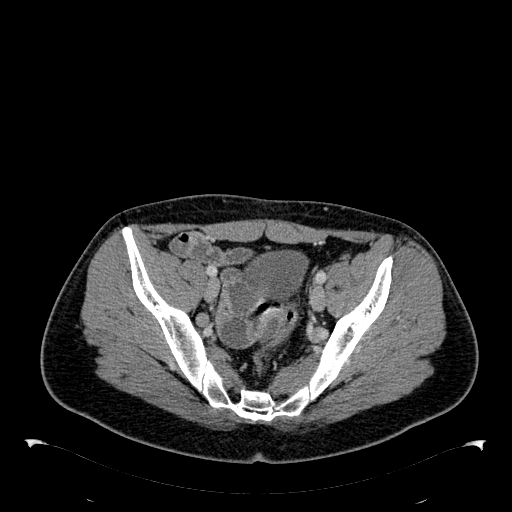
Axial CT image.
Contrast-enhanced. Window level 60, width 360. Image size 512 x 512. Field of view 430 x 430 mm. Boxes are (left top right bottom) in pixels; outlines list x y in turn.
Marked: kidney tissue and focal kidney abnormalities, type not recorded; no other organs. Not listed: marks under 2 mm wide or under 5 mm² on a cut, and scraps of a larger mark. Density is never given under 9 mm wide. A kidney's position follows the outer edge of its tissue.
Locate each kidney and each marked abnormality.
No kidney is on this slice, which lies about 14 cm below the level of the kidneys.